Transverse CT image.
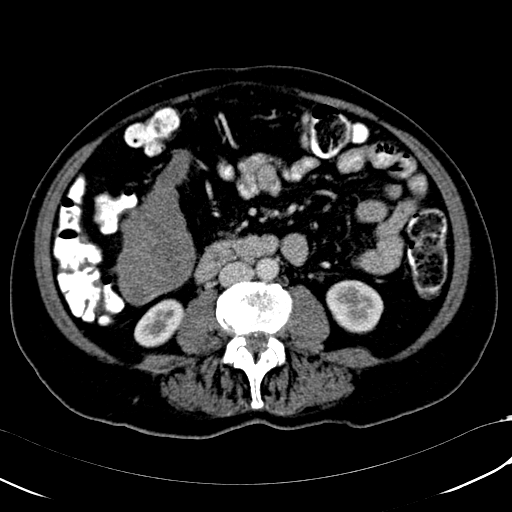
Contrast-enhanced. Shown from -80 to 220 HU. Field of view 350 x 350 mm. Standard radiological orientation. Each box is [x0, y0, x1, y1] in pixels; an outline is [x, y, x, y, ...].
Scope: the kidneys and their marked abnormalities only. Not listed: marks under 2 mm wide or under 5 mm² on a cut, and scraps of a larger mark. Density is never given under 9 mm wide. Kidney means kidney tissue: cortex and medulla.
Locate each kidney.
The right renal parenchyma is at [132, 298, 183, 349], cut through its lower pole. Left kidney tissue: [325, 278, 384, 334], cut through its lower pole.
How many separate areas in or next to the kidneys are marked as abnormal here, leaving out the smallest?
None.
No focal lesion is recorded in either kidney on this cut.